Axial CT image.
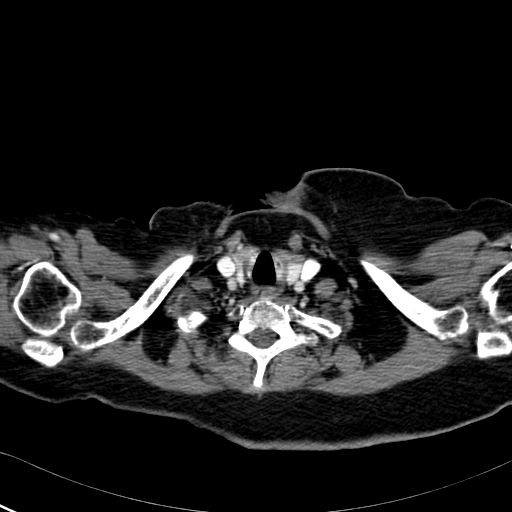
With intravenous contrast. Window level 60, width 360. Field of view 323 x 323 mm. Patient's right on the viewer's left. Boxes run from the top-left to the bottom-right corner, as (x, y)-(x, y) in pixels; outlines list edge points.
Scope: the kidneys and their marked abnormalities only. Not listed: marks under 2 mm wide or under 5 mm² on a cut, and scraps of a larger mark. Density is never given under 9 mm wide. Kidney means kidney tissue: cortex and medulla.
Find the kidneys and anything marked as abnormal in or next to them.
No kidney is on this slice, which lies about 26 cm above the level of the kidneys.